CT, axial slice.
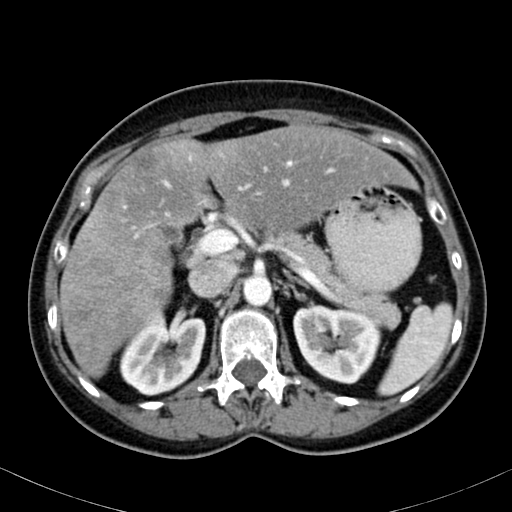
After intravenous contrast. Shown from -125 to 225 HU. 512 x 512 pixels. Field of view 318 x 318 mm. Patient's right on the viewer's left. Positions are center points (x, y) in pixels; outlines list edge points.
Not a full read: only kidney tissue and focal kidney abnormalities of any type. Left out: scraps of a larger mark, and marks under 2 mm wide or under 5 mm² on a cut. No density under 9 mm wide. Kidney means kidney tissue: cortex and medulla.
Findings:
Right kidney tissue: outline (157, 319) (161, 319) (163, 321) (167, 326) (168, 331) (174, 327) (178, 327) (191, 319) (201, 319) (205, 323) (206, 337) (203, 343) (200, 361) (187, 380) (175, 388) (159, 395) (146, 395) (139, 392) (136, 387) (129, 384) (123, 378) (120, 363) (125, 349) (136, 334) (146, 324). Left kidney tissue: outline (307, 306) (323, 306) (325, 308) (336, 311) (355, 312) (371, 318) (378, 323) (379, 342) (377, 349) (369, 366) (356, 383) (345, 384) (327, 377) (315, 369) (304, 356) (298, 340) (296, 339) (296, 335) (293, 328) (293, 320) (301, 309), cut through its upper third.
No focal abnormality is marked in either kidney on this image.